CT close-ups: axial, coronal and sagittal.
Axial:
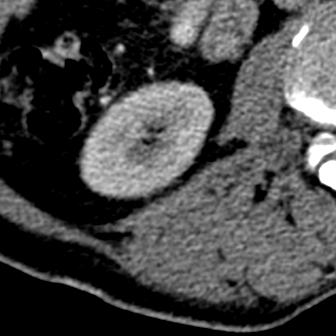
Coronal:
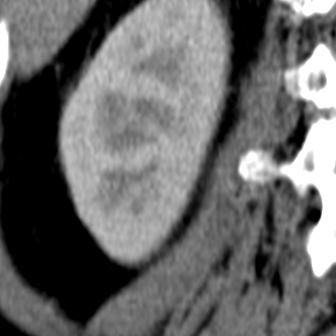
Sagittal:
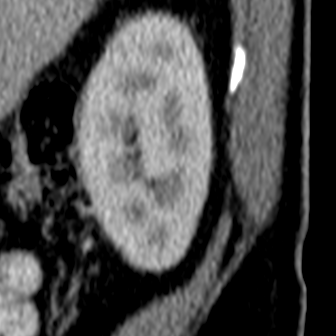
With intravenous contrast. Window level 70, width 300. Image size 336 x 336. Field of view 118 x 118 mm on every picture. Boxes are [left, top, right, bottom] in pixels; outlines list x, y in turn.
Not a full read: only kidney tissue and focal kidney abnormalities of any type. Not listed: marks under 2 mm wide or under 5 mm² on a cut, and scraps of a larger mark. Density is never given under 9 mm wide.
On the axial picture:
The right renal parenchyma is at [80, 80, 218, 200]; the slice crosses its lower third.
The right kidney shows no marked abnormality here.
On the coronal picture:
Right kidney tissue: [57, 0, 234, 267].
No abnormality is recorded in the right kidney on this cut.
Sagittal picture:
Right kidney [77, 11, 216, 276].
The right kidney shows no marked abnormality here.